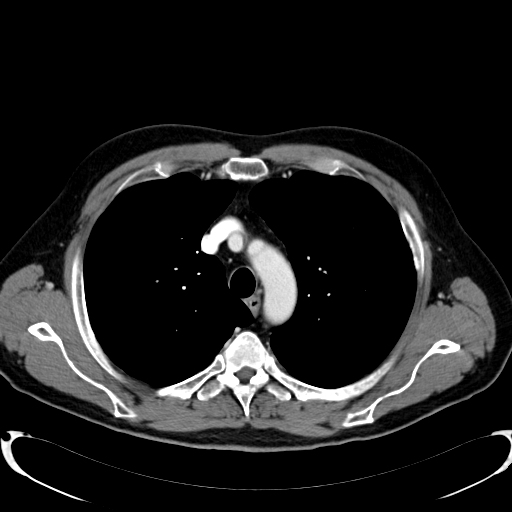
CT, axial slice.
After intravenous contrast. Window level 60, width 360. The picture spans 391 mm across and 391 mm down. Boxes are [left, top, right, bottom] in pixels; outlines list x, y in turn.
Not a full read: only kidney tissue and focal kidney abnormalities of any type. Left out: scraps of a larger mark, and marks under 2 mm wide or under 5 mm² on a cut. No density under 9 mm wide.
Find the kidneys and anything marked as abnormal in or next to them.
No kidney is on this slice, which lies about 24 cm above the level of the kidney.